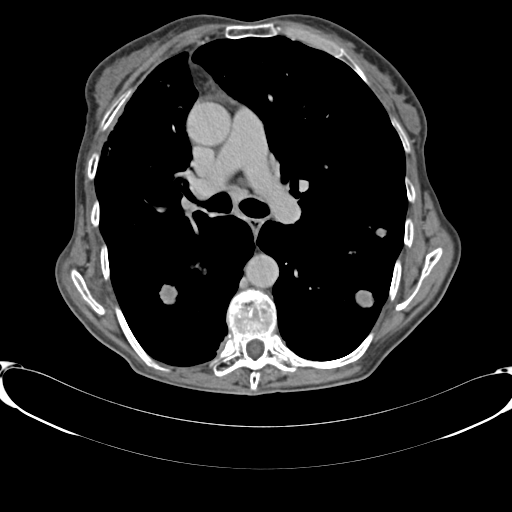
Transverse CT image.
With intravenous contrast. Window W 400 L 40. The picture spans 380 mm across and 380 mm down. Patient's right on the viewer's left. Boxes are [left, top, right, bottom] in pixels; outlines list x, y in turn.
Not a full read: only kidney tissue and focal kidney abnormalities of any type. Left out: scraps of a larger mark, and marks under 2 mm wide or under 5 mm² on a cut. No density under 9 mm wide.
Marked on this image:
No kidney is on this slice, which lies roughly 11 cm above the level of the kidneys.